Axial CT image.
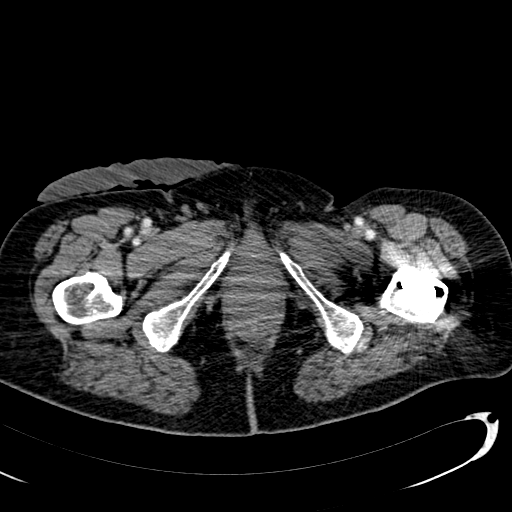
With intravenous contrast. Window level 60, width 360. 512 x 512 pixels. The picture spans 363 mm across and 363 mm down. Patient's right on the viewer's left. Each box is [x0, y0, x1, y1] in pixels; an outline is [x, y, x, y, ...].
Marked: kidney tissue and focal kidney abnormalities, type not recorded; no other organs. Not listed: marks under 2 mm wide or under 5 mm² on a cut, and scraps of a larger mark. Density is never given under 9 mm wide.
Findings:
The slice lies below the level of the kidneys, by roughly 18 cm; no kidney tissue is cut.